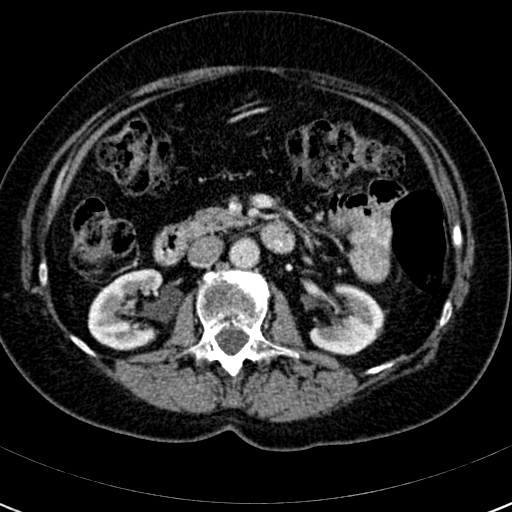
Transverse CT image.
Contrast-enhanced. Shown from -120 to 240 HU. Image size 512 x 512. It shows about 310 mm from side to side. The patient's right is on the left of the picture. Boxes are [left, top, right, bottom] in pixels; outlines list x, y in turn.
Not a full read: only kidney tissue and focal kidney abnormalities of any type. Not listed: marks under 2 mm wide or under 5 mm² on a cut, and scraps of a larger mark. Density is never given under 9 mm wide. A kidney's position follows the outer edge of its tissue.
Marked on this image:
Right kidney tissue: [86, 267, 164, 350]. Left kidney tissue: [309, 283, 385, 355], at the level of its interpolar region.
| Finding and side | Description | Size on this cut | Attenuation | Position |
|---|---|---|---|---|
| focal lesion, left kidney | lateral part | 7 mm | - | [374, 325, 385, 339] |
No focal abnormality is marked in the right kidney on this image.